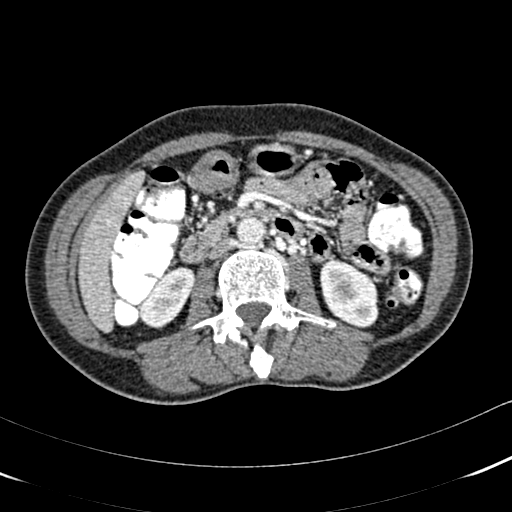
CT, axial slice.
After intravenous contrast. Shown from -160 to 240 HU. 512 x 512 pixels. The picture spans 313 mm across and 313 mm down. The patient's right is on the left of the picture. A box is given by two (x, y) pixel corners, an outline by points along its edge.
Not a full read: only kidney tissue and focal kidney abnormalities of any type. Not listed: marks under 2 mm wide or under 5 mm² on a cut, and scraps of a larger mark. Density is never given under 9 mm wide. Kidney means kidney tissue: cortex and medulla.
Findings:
Right kidney (137, 267)-(196, 328), cut through its lower pole. The left renal parenchyma is at (319, 258)-(380, 329), at the level of its lower pole.
No abnormality is recorded in either kidney on this cut.